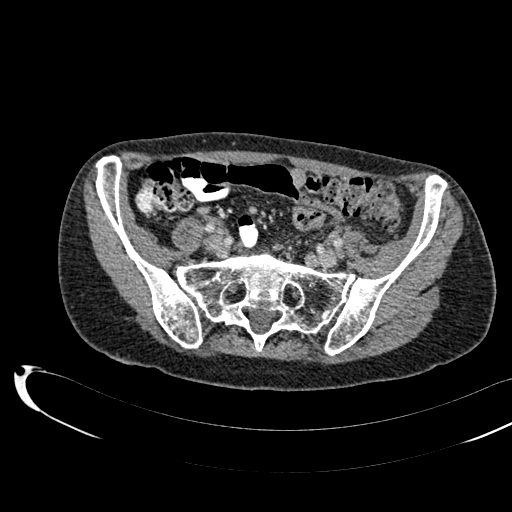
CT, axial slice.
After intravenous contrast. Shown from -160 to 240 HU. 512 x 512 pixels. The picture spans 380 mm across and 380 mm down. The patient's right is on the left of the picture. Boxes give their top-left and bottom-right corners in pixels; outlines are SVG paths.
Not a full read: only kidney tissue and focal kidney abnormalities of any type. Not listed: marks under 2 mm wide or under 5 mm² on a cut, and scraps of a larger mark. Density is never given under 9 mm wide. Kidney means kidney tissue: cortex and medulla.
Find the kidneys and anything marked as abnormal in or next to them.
This slice is about 10 cm below the level of the kidneys and shows no kidney.